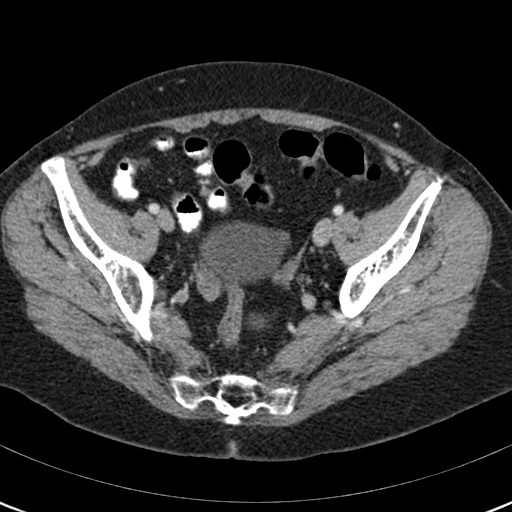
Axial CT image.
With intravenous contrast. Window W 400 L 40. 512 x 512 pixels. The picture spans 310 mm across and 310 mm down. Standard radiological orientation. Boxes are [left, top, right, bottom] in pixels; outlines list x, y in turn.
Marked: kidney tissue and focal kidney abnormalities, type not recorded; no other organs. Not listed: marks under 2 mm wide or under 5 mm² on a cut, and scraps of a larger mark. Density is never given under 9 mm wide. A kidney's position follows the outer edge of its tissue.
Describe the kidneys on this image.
No kidney is on this slice, which lies about 14 cm below the level of the kidneys.